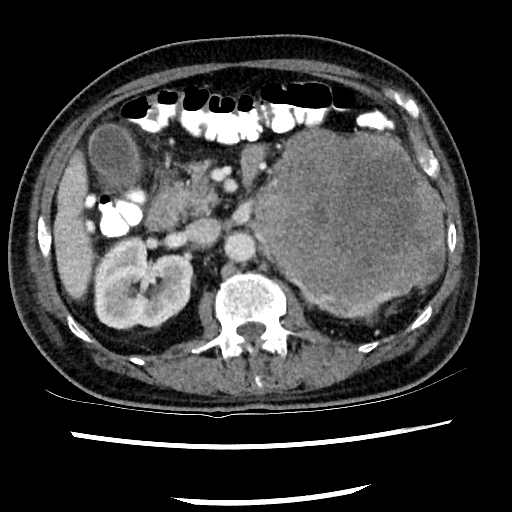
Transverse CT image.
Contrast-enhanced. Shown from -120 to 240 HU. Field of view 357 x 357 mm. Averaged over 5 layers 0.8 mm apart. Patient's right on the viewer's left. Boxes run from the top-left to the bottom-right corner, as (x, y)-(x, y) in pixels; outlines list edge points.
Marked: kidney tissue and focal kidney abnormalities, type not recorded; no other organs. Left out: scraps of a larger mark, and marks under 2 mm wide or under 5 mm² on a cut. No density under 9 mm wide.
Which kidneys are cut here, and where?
The right renal parenchyma is at (94, 236)-(196, 331). No left kidney tissue is outlined on this cut, only the lesion.
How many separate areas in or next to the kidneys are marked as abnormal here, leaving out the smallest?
One.
- The left kidney has a lesion of 142 x 124 mm, outline (305, 130) (321, 130) (332, 133) (336, 136) (352, 136) (359, 134) (391, 135) (387, 138) (401, 146) (408, 153) (420, 177) (437, 192) (439, 196) (440, 195) (443, 216) (443, 233) (446, 243) (446, 264) (443, 272) (441, 272) (441, 277) (438, 280) (426, 285) (414, 287) (398, 298) (392, 298) (387, 300) (381, 307) (378, 308) (373, 315) (365, 317) (340, 318) (329, 313) (325, 309) (315, 305) (305, 298) (300, 293) (297, 287) (286, 278) (284, 273) (280, 270) (277, 264) (273, 250) (264, 239) (258, 227) (255, 217) (255, 204) (259, 194) (266, 184) (266, 177) (269, 169) (282, 154) (290, 139); mean about 50 HU.
No lesion is recorded in the right kidney on this cut.